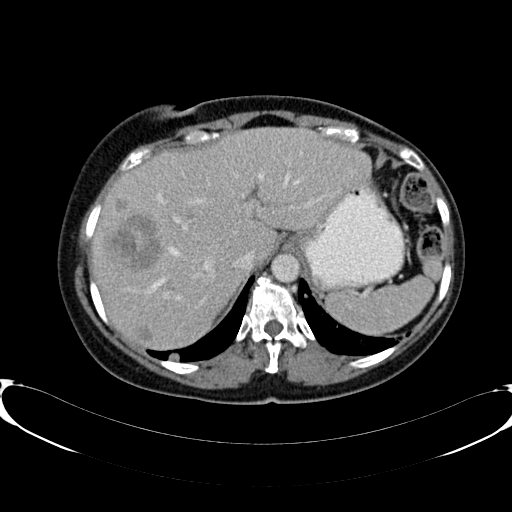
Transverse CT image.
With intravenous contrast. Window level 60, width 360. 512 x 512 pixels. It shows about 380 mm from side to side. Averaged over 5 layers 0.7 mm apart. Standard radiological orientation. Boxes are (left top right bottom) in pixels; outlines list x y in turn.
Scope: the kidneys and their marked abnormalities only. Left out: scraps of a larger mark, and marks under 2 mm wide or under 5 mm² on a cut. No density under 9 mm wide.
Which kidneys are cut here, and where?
The slice lies above the level of the kidneys, by less than 3 cm; no kidney tissue is cut.
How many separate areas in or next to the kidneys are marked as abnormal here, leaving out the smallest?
None.